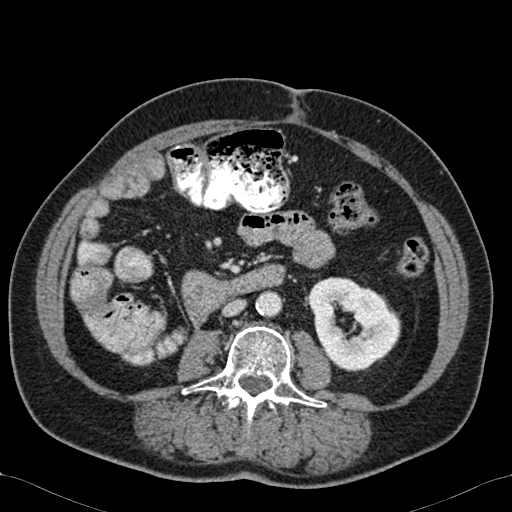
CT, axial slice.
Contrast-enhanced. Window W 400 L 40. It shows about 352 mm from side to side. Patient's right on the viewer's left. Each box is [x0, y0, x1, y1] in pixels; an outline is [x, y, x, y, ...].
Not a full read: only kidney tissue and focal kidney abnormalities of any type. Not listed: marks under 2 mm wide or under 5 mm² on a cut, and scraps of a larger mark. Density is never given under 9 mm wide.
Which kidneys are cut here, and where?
The right kidney is absent. The left renal parenchyma is at [308, 276, 402, 372].
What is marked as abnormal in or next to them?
None to list on this cut.